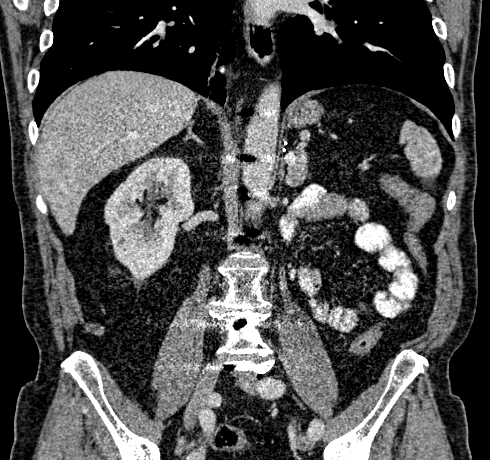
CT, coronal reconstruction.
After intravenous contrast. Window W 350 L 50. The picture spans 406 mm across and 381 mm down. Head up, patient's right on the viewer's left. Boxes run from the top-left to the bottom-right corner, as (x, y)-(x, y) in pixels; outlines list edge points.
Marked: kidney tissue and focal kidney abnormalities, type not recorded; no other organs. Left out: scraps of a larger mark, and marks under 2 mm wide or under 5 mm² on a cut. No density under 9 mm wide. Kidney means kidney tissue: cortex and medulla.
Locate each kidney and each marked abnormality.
Right kidney tissue: outline (157, 157) (177, 159) (182, 161) (187, 166) (189, 169) (190, 182) (192, 186) (192, 200) (194, 211) (189, 216) (188, 219) (185, 219) (180, 223) (168, 262) (158, 273) (144, 278) (139, 278) (119, 259) (114, 251) (111, 232) (106, 223) (106, 220) (104, 219) (104, 213) (107, 202) (120, 184) (123, 183) (138, 167) (145, 162). The left kidney is not seen on this cut.
The right kidney has a focal abnormality of 6 x 4 mm, lateral part, at (116, 238)-(126, 245).